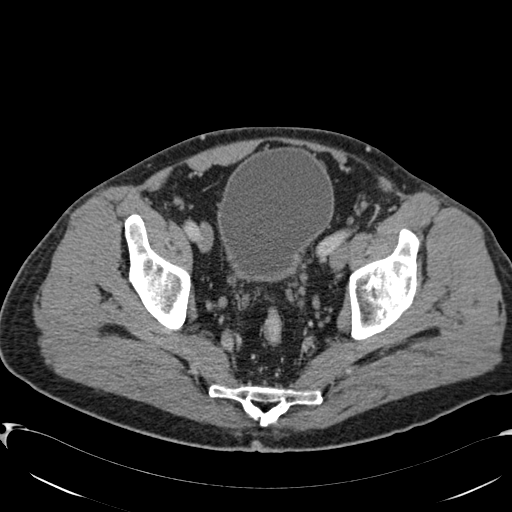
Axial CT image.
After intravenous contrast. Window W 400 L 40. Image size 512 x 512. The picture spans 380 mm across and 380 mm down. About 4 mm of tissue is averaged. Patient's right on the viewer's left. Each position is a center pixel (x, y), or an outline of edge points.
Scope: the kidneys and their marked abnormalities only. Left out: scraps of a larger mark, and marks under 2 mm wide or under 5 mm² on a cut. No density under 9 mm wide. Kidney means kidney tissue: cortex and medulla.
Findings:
The slice lies below the level of the kidney, by about 15 cm; no kidney tissue is cut.